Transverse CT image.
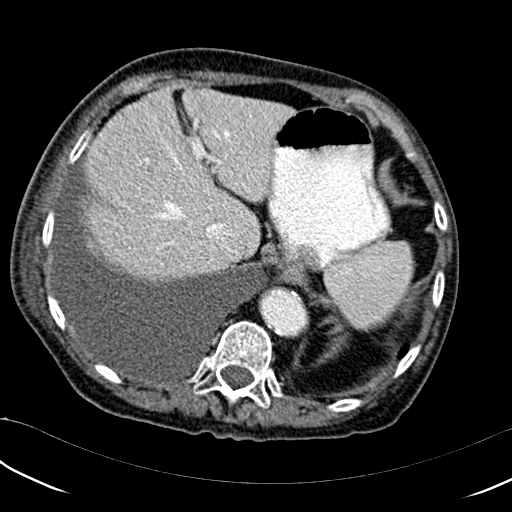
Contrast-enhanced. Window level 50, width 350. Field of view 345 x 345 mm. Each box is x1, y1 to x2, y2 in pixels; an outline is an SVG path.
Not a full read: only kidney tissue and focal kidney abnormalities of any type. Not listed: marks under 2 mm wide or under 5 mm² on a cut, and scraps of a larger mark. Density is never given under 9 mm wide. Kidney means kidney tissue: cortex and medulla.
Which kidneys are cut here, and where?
No kidney is on this slice, which lies less than 3 cm above the level of the kidney.
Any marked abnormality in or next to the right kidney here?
No.
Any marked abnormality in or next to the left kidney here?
No.